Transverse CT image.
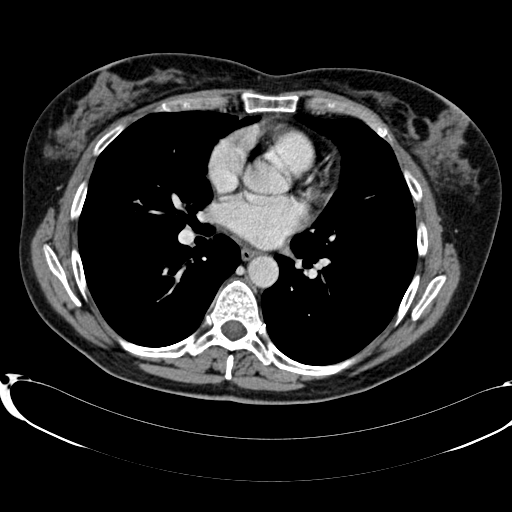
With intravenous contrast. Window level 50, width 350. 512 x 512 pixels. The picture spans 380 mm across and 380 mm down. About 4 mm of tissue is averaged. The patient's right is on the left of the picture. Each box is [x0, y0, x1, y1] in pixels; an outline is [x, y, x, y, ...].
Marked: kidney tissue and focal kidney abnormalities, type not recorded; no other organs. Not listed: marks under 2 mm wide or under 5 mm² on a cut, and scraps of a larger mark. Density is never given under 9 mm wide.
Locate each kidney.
The slice lies above the level of the kidneys, by roughly 15 cm; no kidney tissue is cut.
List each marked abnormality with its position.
None.